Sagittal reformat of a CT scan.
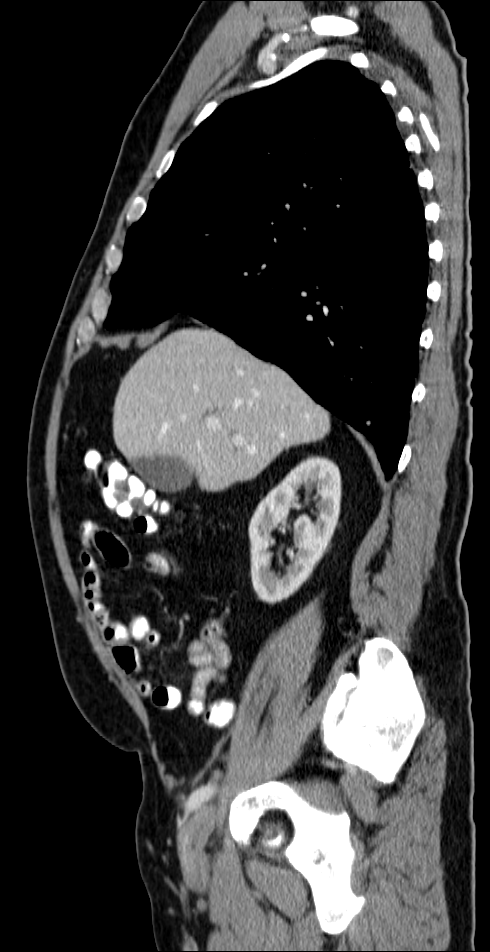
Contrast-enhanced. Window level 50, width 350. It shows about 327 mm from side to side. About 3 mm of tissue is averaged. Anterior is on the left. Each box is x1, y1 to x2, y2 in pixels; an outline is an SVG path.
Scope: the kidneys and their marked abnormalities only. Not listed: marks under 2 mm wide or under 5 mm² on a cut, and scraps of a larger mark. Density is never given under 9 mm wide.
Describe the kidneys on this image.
Right kidney x1=247 y1=454 x2=343 y2=606.
The right kidney shows no marked focal lesion here.